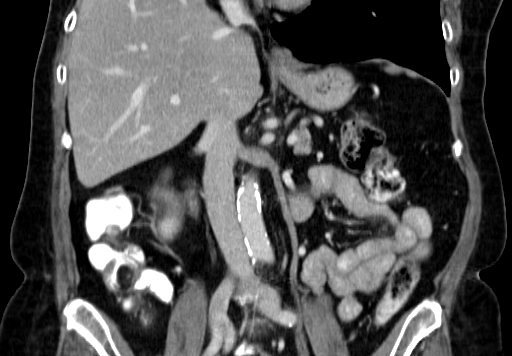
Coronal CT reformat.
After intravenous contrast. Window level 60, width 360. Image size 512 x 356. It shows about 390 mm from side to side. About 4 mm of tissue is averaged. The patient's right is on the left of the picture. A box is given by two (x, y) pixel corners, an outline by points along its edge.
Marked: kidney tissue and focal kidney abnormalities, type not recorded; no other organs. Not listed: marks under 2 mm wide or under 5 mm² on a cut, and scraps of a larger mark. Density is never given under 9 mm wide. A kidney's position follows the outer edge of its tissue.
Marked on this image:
The right renal parenchyma is at (158, 191)-(181, 238). The left kidney is not seen on this cut.
No lesion is recorded in the right kidney on this cut.